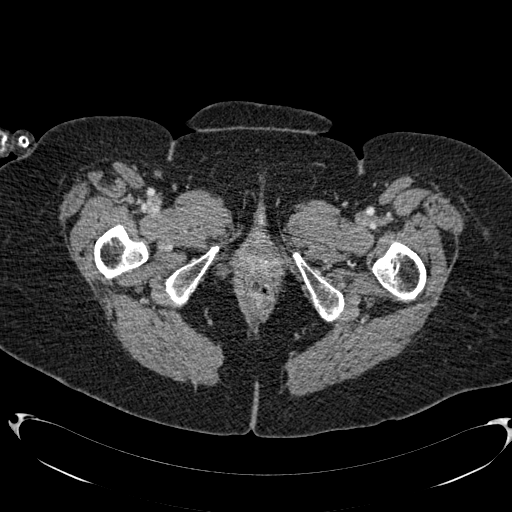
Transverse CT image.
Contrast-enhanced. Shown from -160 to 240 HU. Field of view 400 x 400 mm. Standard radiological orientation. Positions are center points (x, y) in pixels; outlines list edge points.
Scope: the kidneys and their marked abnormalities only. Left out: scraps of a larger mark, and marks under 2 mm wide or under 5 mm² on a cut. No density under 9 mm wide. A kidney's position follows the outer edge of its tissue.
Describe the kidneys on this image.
The slice lies below the level of the kidneys, by about 18 cm; no kidney tissue is cut.